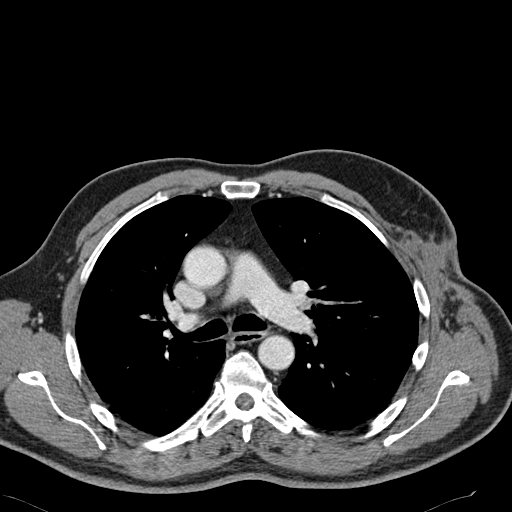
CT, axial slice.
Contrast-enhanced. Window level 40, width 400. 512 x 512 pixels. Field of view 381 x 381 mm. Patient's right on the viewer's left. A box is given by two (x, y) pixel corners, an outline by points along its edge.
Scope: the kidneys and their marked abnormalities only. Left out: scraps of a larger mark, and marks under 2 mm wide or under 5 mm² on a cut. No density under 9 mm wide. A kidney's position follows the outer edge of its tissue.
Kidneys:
This slice is roughly 16 cm above the level of the kidneys and shows no kidney.